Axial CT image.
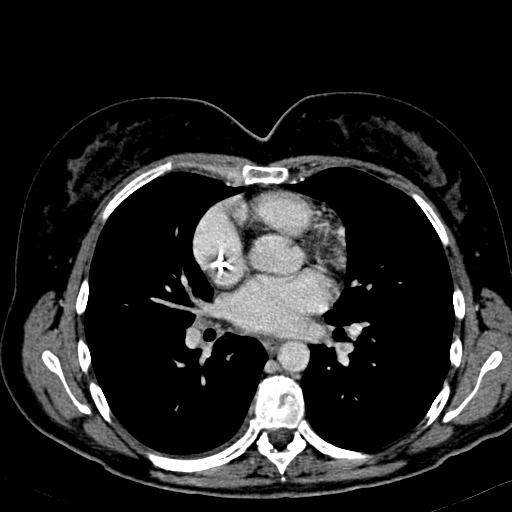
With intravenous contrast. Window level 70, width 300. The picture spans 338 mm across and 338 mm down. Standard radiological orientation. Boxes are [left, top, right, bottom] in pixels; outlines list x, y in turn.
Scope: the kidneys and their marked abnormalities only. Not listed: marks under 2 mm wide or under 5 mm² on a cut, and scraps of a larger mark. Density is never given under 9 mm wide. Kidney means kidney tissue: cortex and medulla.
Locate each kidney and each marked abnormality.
This slice is about 10 cm above the level of the kidneys and shows no kidney.